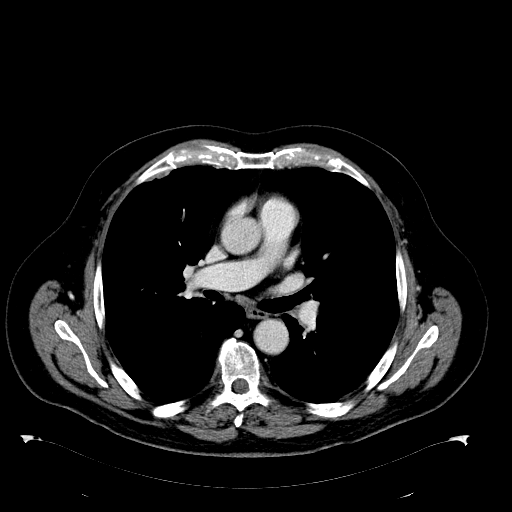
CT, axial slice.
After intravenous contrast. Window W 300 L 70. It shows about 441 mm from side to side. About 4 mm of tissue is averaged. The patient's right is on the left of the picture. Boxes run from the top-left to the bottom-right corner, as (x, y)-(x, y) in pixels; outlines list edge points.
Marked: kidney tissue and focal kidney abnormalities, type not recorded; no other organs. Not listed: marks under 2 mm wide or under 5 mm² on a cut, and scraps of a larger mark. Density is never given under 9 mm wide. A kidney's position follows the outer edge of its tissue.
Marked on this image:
No kidney is on this slice, which lies roughly 12 cm above the level of the kidneys.